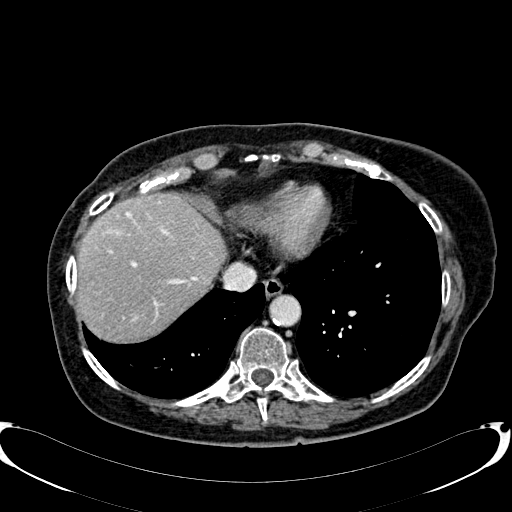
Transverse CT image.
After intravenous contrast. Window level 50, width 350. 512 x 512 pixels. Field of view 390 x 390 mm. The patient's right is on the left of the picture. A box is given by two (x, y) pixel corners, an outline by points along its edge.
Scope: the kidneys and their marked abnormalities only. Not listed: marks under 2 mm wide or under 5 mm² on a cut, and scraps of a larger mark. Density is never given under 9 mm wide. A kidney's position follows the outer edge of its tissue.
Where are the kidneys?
This slice is roughly 6 cm above the level of the kidney and shows no kidney.
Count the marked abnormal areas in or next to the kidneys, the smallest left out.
None.